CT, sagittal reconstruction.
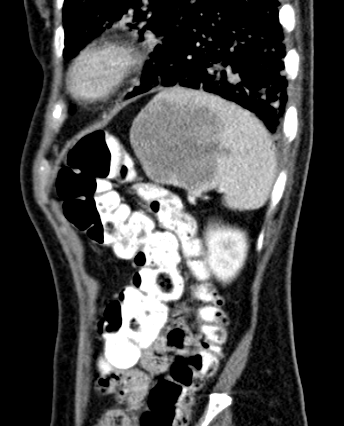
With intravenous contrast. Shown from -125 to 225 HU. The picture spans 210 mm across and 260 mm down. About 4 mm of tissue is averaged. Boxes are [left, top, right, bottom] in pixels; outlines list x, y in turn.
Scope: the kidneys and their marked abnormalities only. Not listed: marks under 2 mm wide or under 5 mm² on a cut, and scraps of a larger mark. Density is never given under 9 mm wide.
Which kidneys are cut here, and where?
The left renal parenchyma is at [202, 222, 250, 285].
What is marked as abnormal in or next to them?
No focal abnormality is marked in the left kidney on this image.